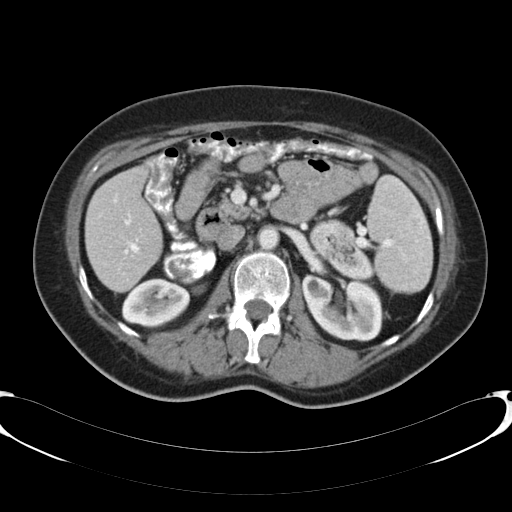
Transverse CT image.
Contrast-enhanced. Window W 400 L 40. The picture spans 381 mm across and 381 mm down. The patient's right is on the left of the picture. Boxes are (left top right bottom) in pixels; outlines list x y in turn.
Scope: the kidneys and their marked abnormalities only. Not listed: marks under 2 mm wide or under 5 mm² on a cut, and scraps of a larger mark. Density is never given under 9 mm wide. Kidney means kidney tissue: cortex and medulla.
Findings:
Right kidney tissue: (120 277 192 329), cut through its lower pole. The left renal parenchyma is at (301 274 384 343).
No focal abnormality is marked in either kidney on this image.